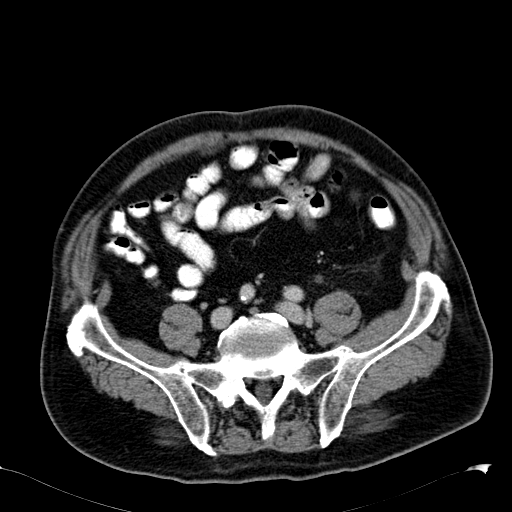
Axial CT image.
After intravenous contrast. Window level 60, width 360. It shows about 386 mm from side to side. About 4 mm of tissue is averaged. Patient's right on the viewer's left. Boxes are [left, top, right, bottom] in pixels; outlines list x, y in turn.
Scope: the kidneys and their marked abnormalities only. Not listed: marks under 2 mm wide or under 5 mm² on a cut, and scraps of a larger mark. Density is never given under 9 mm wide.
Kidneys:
No kidney is on this slice, which lies roughly 3 cm below the level of the kidney.